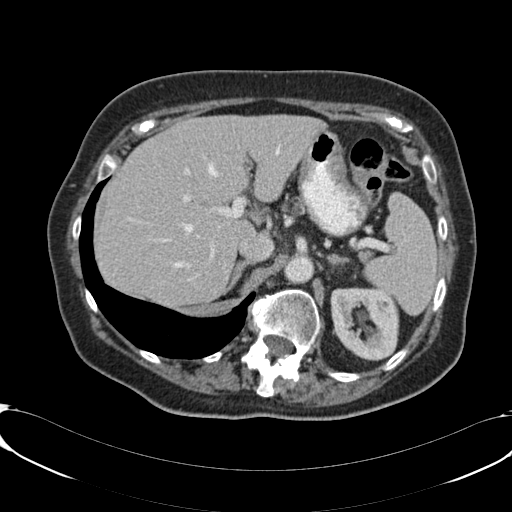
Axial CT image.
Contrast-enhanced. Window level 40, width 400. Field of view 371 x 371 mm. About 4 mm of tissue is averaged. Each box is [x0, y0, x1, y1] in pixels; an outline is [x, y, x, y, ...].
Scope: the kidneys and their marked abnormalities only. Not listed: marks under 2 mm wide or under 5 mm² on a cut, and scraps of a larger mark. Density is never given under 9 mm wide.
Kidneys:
The right kidney is not seen on this cut. Left kidney tissue: [329, 286, 401, 363].
Left renal focal abnormality, at [382, 300, 389, 307]; smaller than 5 mm in this plane.